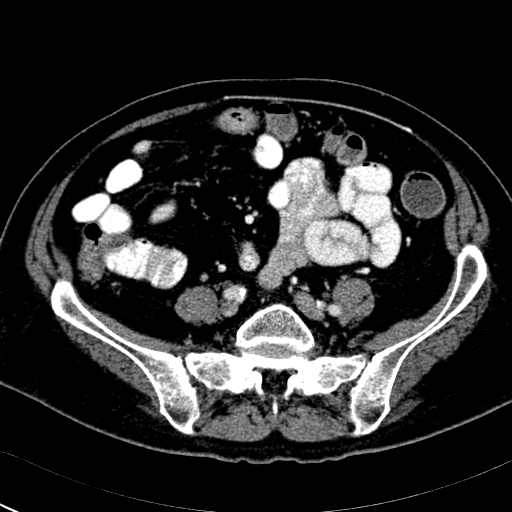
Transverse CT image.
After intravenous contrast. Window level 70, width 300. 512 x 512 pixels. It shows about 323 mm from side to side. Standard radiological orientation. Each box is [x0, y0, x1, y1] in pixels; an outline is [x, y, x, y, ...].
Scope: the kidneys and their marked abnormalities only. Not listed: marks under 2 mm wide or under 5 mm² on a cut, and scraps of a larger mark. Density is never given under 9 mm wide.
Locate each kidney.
This slice is about 5 cm below the level of the kidneys and shows no kidney.
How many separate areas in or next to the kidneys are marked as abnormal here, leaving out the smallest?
None.